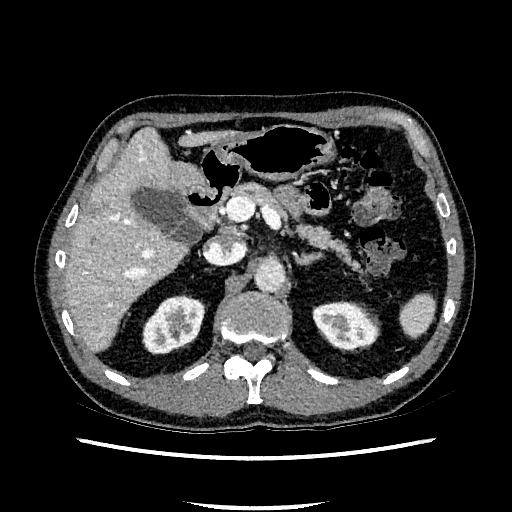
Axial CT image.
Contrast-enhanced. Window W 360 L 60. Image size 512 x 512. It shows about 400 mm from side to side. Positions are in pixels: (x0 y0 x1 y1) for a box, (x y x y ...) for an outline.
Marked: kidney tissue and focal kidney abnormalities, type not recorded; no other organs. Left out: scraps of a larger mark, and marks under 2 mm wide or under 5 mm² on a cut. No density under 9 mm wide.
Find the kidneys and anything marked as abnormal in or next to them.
Right kidney tissue: outline (177 297 186 297 190 300 198 301 204 306 204 316 202 319 200 330 198 331 196 337 187 345 173 349 168 353 151 353 150 350 147 349 145 346 145 343 143 342 143 330 145 329 145 325 148 319 155 313 161 303 169 300 170 298); the slice crosses its upper pole. Left kidney tissue: outline (334 302 351 302 361 306 367 316 378 325 379 335 374 342 369 346 357 347 353 350 338 348 330 343 324 334 317 328 314 320 314 310 316 307 325 305 326 303), at the level of its upper pole.
No lesion is recorded in either kidney on this cut.